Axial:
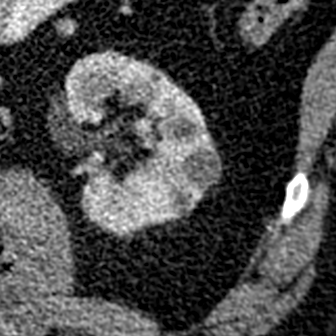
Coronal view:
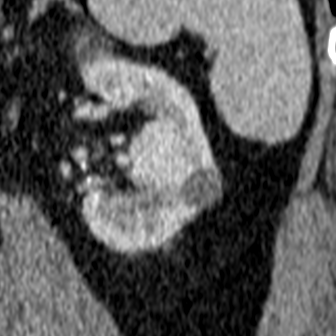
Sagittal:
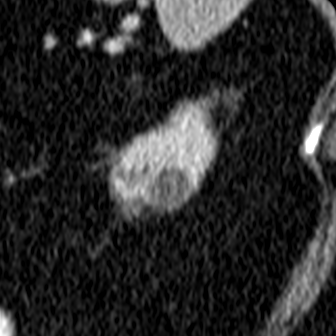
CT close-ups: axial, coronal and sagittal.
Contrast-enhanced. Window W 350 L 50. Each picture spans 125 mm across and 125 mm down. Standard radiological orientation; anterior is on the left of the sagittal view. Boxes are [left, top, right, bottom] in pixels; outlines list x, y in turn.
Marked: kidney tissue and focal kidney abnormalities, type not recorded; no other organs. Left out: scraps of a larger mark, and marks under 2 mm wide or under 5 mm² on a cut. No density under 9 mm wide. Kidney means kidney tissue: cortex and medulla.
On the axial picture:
Left kidney tissue: outline [96, 54, 115, 54, 128, 59, 135, 59, 150, 65, 158, 72, 151, 76, 150, 78, 156, 82, 160, 79, 160, 75, 163, 74, 186, 95, 186, 97, 198, 109, 202, 117, 205, 127, 209, 133, 212, 146, 200, 146, 191, 149, 184, 156, 184, 160, 182, 162, 182, 175, 187, 182, 185, 184, 175, 184, 169, 192, 171, 205, 174, 209, 180, 212, 179, 216, 172, 220, 168, 220, 160, 224, 154, 224, 152, 226, 145, 226, 133, 232, 117, 232, 90, 218, 89, 214, 85, 210, 85, 194, 87, 190, 90, 189, 95, 194, 97, 194, 100, 191, 100, 186, 98, 184, 89, 182, 90, 168, 93, 165, 99, 163, 101, 167, 106, 168, 114, 176, 119, 176, 127, 172, 136, 163, 136, 161, 147, 155, 154, 141, 154, 131, 152, 129, 152, 125, 142, 117, 142, 113, 136, 107, 124, 100, 111, 101, 104, 109, 104, 112, 97, 113, 93, 119, 79, 119, 71, 113, 67, 100, 67, 75, 79, 61], cut through its mid portion.
Left renal lesion, at [88, 180, 102, 196]; under 5 mm on this cut. 27 by 16 mm lesion of the left kidney, posterolateral part, outline [199, 146, 211, 147, 219, 157, 219, 161, 221, 163, 221, 180, 209, 190, 203, 192, 196, 186, 193, 185, 191, 189, 194, 195, 194, 203, 186, 213, 180, 213, 171, 206, 169, 191, 174, 184, 184, 184, 187, 181, 182, 176, 182, 161, 184, 159, 184, 155, 190, 149]; about 25 HU inside, hypodense to the adjacent parenchyma (115 HU). 11 by 9 mm lesion of the left kidney, at [168, 115, 202, 142]; average density 10 HU, close to water in density.
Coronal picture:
Left kidney tissue: outline [107, 51, 133, 56, 145, 61, 173, 77, 186, 90, 200, 114, 205, 135, 209, 139, 213, 159, 220, 169, 218, 173, 211, 169, 197, 169, 188, 177, 182, 187, 184, 191, 184, 201, 187, 205, 199, 205, 202, 207, 169, 245, 137, 254, 118, 252, 104, 244, 96, 236, 83, 216, 83, 200, 87, 195, 88, 190, 93, 186, 100, 186, 114, 192, 123, 192, 133, 187, 135, 179, 138, 175, 138, 166, 140, 162, 139, 157, 134, 152, 134, 138, 150, 119, 150, 115, 147, 113, 117, 112, 113, 110, 105, 104, 88, 80, 83, 65, 87, 61, 98, 60].
Left renal lesion, at [62, 26, 112, 63]; only its edge is cut here. The left kidney has a lesion of 16 by 14 mm, lateral part, at [180, 167, 223, 207].
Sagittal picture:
Left kidney tissue: outline [189, 105, 206, 105, 212, 113, 212, 123, 216, 135, 216, 151, 207, 175, 198, 185, 191, 188, 188, 176, 182, 170, 162, 169, 155, 175, 147, 187, 147, 196, 150, 201, 149, 206, 143, 207, 140, 204, 141, 199, 137, 197, 132, 198, 128, 201, 122, 201, 115, 184, 115, 170, 118, 157, 121, 152, 137, 137, 160, 128, 167, 122, 169, 117, 180, 112].
9 by 6 mm lesion of the left kidney, at [120, 195, 144, 219]. Lesion of the left kidney, 18 by 16 mm, at [144, 167, 193, 208].
The lesion at [167, 144, 223, 215] (axial), [180, 167, 223, 207] (coronal) and [144, 167, 193, 208] (sagittal) is one and the same: left kidney, lateral mid portion, transverse 19 mm, AP 25 mm, craniocaudal 14 mm.